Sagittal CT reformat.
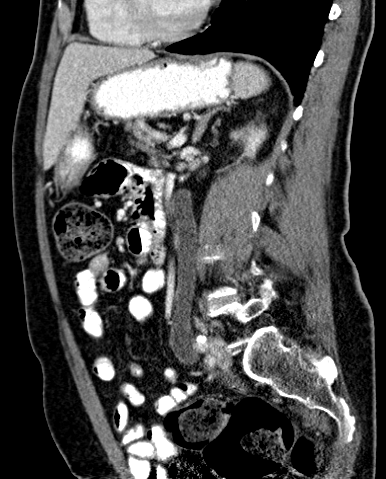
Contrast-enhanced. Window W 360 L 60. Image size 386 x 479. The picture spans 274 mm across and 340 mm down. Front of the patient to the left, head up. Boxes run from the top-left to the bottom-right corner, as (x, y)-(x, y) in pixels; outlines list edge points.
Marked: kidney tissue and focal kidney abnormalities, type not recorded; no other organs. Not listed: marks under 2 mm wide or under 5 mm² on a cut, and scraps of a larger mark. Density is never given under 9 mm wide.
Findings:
Left kidney tissue: (228, 120)-(268, 159).
The left kidney shows no marked focal lesion here.